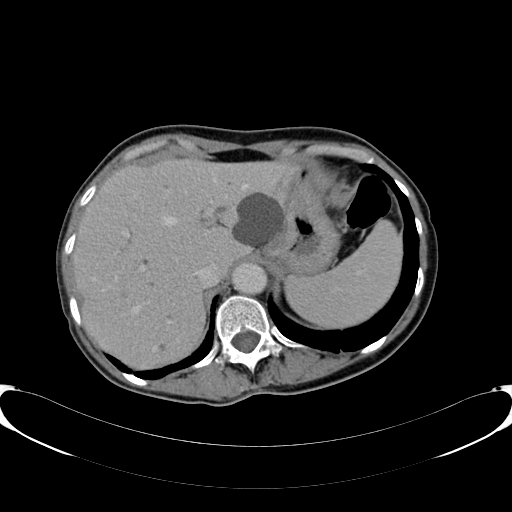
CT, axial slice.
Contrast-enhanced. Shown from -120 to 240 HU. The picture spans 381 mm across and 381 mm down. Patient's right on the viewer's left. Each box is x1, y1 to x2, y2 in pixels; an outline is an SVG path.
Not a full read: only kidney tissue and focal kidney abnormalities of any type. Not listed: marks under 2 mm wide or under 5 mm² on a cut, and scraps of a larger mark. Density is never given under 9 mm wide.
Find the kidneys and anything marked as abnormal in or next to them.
No kidney is on this slice, which lies less than 3 cm above the level of the kidneys.